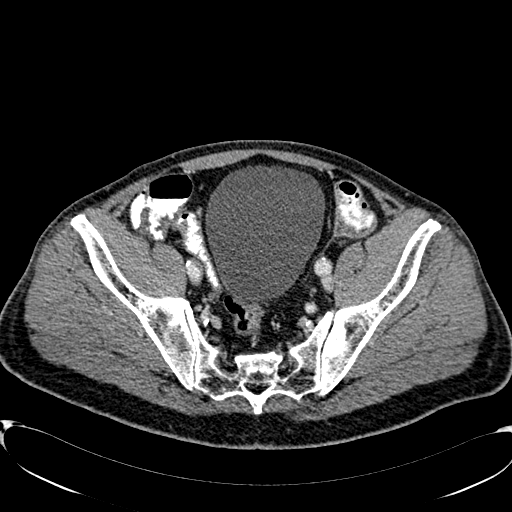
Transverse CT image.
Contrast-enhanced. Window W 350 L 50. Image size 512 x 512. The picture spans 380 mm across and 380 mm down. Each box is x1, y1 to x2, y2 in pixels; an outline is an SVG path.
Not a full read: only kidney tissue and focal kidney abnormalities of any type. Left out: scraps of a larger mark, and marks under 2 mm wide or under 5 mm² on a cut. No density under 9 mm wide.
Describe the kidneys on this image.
No kidney is on this slice, which lies roughly 11 cm below the level of the kidney.